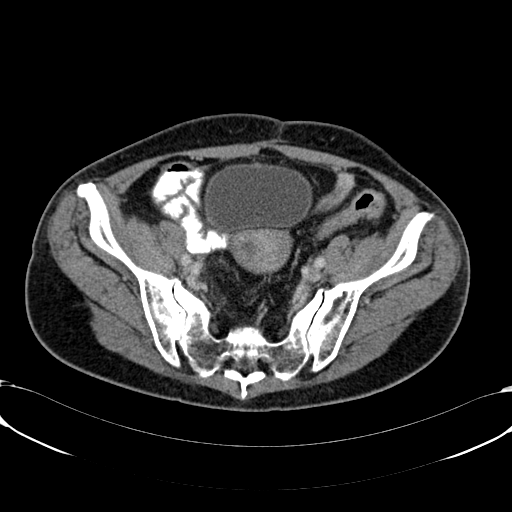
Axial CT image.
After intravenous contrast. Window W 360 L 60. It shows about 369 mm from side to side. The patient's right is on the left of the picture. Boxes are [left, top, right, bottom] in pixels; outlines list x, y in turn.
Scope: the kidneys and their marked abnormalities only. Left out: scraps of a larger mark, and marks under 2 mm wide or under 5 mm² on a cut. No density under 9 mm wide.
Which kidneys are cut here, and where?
The slice lies below the level of the kidneys, by roughly 9 cm; no kidney tissue is cut.
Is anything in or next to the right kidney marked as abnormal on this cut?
No.
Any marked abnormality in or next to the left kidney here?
No.